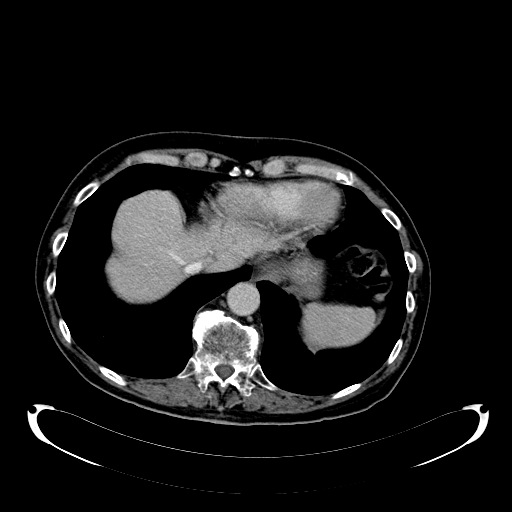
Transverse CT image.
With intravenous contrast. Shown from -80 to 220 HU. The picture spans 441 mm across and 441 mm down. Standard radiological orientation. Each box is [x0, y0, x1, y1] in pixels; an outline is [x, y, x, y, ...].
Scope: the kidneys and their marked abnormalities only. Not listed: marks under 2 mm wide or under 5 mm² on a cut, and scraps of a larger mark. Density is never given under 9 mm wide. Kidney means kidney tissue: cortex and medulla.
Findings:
This slice is less than 3 cm above the level of the kidneys and shows no kidney.